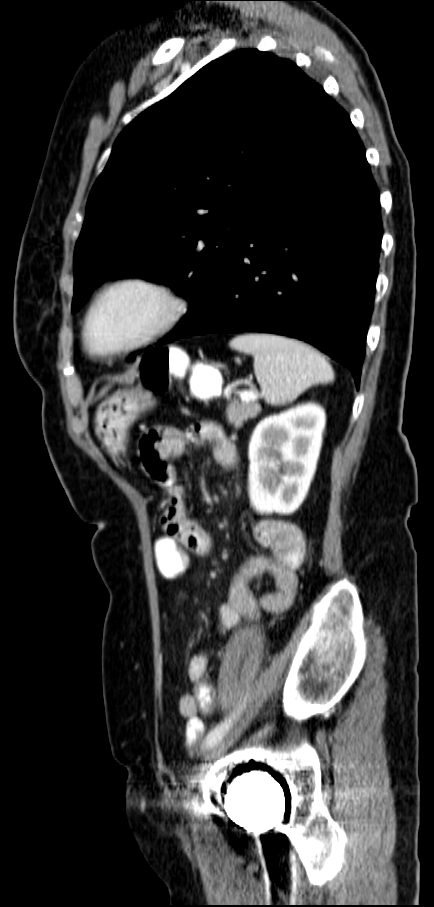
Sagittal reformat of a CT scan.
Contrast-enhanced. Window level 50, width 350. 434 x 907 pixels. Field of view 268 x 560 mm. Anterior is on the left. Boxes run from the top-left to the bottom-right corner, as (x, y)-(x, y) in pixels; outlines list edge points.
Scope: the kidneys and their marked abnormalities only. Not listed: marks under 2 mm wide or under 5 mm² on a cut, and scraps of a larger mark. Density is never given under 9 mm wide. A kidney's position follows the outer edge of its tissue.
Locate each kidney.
Left kidney tissue: outline (307, 403) (318, 405) (323, 409) (326, 415) (326, 424) (324, 428) (323, 441) (321, 444) (320, 456) (316, 464) (313, 479) (305, 497) (305, 500) (298, 509) (294, 511) (291, 515) (279, 515) (274, 513) (269, 515) (261, 514) (253, 508) (249, 496) (248, 475) (250, 461) (248, 458) (248, 447) (251, 436) (260, 422) (265, 420) (269, 416) (277, 415) (293, 407).
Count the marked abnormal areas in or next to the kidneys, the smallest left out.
None.
No abnormality is recorded in the left kidney on this cut.